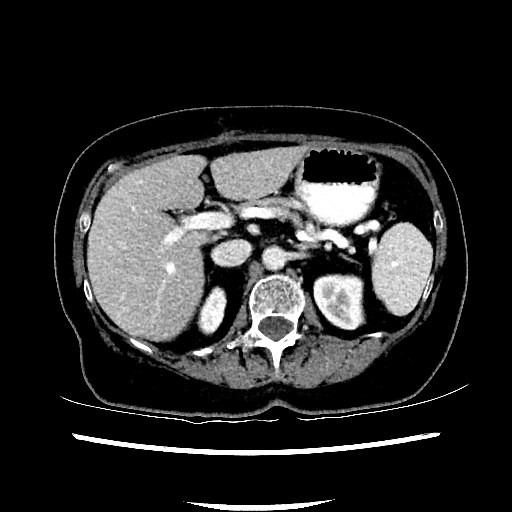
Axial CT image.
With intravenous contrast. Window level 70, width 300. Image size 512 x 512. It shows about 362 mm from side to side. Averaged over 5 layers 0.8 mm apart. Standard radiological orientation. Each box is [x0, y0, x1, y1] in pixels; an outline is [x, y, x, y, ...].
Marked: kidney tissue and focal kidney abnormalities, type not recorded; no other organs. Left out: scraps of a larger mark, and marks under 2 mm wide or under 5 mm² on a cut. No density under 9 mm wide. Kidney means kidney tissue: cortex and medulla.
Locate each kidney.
Right kidney tissue: outline [215, 288, 220, 288, 224, 292, 224, 298, 226, 300, 226, 305, 223, 314, 224, 318, 215, 333, 206, 333, 202, 331, 200, 328, 200, 312, 203, 307, 203, 304]; the slice crosses its upper pole. Left kidney tissue: outline [329, 276, 350, 276, 353, 278, 357, 278, 361, 282, 362, 323, 355, 330, 342, 329, 333, 324, 327, 319, 316, 302, 314, 297, 314, 284, 316, 284, 317, 281, 321, 278], cut through its upper pole.
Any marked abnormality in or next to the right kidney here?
No. No focal abnormality is marked in the right kidney on this image.
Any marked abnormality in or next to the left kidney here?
No. The left kidney shows no marked abnormality here.